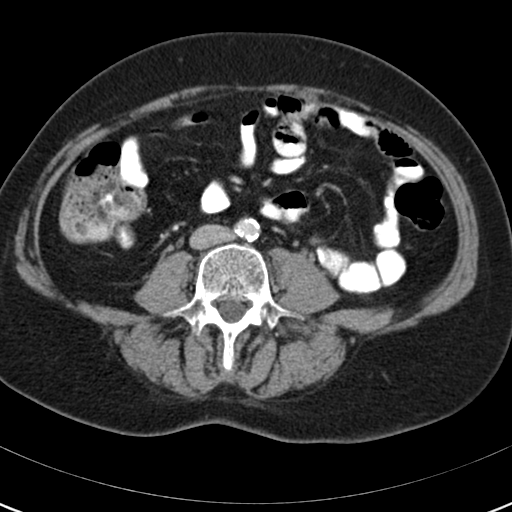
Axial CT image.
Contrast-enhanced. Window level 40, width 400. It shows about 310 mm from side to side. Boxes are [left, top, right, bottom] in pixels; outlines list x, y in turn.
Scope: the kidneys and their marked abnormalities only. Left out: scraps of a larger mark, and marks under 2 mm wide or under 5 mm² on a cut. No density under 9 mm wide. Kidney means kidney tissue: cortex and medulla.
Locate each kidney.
No kidney is on this slice, which lies roughly 3 cm below the level of the kidneys.
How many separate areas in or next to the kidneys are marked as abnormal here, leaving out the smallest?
None.